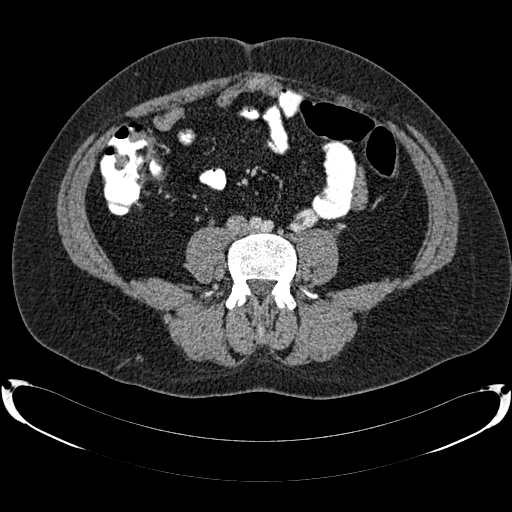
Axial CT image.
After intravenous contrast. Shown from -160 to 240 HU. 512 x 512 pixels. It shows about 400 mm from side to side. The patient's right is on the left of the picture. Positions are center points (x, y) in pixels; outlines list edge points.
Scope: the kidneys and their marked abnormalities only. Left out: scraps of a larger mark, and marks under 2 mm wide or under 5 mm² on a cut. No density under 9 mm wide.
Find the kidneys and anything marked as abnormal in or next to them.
This slice is less than 3 cm below the level of the kidneys and shows no kidney.